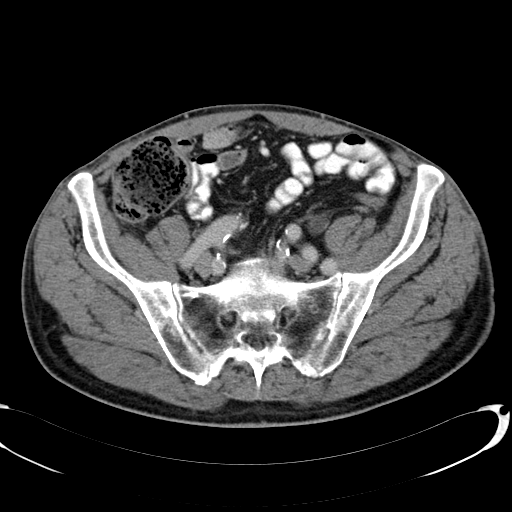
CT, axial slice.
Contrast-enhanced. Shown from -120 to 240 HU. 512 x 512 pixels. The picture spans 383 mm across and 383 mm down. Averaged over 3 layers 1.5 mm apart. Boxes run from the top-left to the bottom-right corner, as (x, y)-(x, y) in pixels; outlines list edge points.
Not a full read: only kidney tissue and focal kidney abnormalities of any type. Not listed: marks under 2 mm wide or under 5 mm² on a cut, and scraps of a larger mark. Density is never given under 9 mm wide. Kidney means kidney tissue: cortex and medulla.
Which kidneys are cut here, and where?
The slice lies below the level of the kidneys, by less than 3 cm; no kidney tissue is cut.
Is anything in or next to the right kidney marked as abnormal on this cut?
No.
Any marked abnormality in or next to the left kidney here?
No.